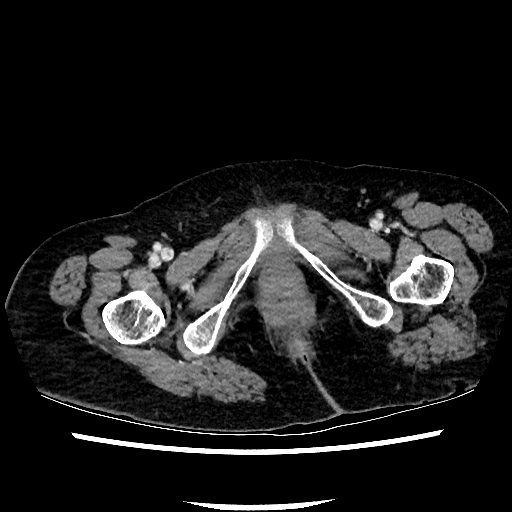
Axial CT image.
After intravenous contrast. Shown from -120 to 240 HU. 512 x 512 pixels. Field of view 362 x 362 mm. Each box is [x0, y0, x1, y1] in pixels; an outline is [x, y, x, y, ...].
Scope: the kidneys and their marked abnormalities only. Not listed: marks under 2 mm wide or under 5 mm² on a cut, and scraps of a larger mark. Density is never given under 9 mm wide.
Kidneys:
No kidney is on this slice, which lies about 20 cm below the level of the kidneys.